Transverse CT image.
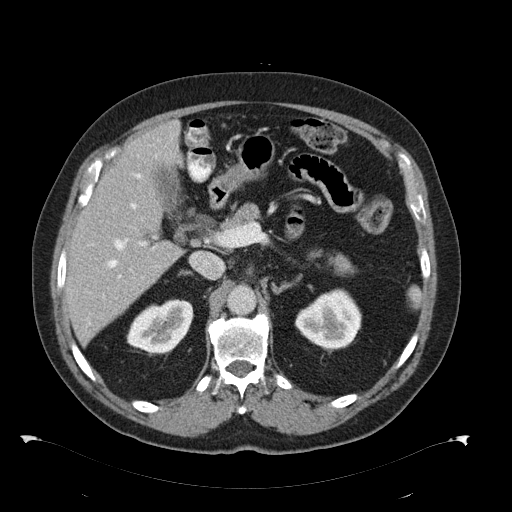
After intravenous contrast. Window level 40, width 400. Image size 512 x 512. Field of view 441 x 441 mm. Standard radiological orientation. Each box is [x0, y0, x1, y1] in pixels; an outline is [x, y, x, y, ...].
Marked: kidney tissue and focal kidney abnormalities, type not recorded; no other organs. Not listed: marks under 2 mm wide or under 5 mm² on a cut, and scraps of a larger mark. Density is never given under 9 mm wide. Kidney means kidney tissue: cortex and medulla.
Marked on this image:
Right kidney [126, 298, 195, 356]; the slice crosses its upper pole. The left renal parenchyma is at [294, 288, 363, 351], cut through its upper pole.
No focal abnormality is marked in either kidney on this image.